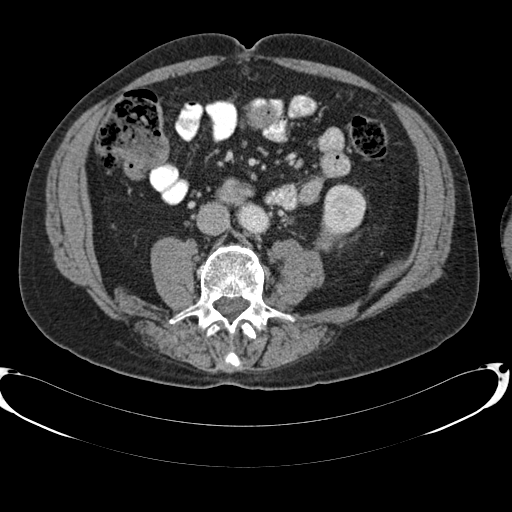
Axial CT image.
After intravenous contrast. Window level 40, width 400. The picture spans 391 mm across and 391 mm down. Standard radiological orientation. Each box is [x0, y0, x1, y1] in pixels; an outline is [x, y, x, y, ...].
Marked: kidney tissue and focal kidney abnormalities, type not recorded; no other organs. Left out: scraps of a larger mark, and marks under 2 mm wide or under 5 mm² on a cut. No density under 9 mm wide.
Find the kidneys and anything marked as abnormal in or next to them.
The right kidney is not seen on this cut. Left kidney [321, 183, 367, 236], at the level of its lower pole.
- Left renal focal abnormality, at [313, 233, 335, 253]; seen only at its margin on this cut.